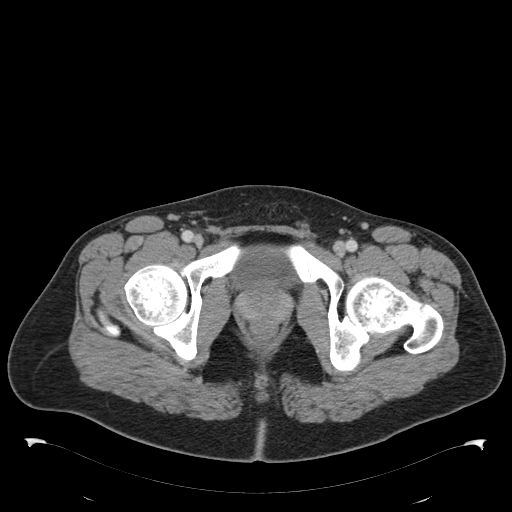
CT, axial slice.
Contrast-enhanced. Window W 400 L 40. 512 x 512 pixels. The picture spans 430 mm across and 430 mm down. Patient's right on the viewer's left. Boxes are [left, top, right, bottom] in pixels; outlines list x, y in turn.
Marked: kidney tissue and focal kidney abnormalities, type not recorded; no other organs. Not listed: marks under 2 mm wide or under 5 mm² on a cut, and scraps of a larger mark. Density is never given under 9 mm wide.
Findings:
This slice is roughly 22 cm below the level of the kidneys and shows no kidney.